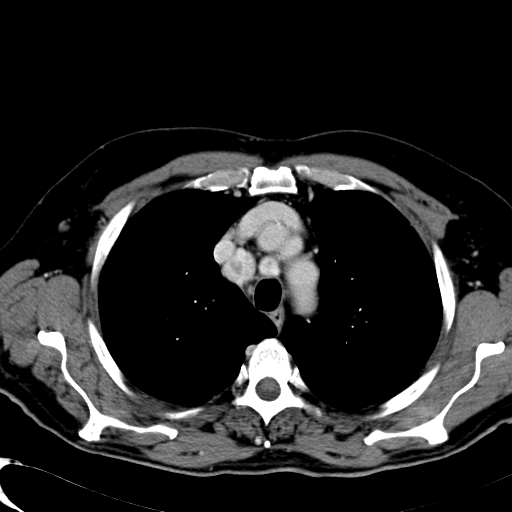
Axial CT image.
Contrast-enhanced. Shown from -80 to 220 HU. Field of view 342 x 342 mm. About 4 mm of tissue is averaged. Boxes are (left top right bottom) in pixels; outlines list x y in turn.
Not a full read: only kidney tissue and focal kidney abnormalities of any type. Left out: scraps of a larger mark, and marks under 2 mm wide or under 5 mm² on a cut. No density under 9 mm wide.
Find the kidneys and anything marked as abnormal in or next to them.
This slice is roughly 21 cm above the level of the kidneys and shows no kidney.